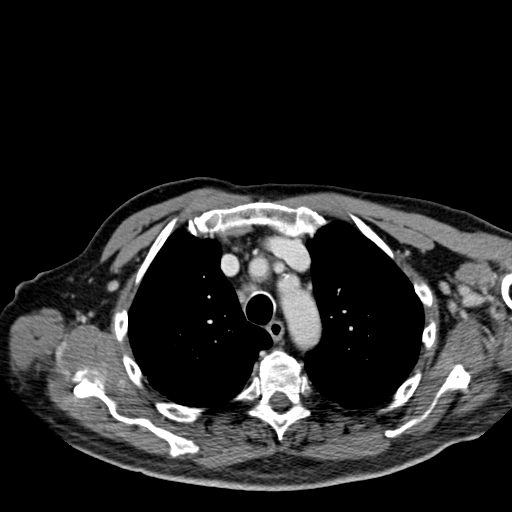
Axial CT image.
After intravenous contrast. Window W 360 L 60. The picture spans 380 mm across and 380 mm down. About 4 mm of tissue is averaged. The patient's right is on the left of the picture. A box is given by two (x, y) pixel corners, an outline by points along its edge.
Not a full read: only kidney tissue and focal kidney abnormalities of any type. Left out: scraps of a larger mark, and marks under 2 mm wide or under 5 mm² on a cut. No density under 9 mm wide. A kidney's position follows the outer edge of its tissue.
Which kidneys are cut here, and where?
The slice lies above the level of the kidney, by roughly 21 cm; no kidney tissue is cut.
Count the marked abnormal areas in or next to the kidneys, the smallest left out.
None.